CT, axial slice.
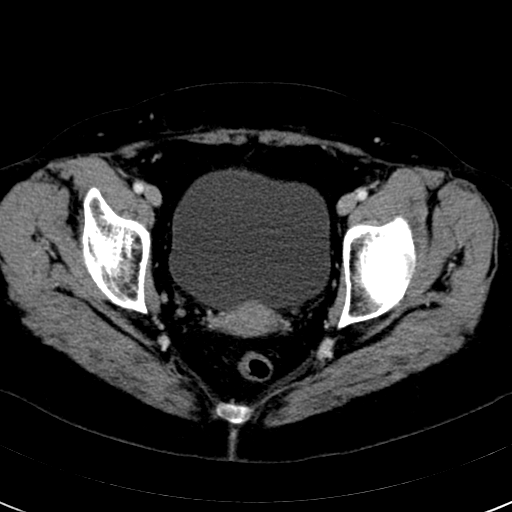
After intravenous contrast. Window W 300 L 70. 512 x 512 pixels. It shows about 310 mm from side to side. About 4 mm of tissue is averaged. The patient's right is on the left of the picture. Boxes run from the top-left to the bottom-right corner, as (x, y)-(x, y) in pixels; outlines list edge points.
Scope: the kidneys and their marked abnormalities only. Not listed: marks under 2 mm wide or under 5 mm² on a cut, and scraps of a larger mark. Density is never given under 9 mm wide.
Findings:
The slice lies below the level of the kidneys, by roughly 18 cm; no kidney tissue is cut.